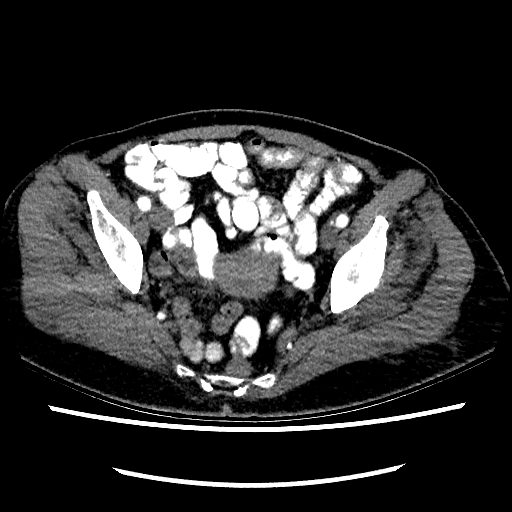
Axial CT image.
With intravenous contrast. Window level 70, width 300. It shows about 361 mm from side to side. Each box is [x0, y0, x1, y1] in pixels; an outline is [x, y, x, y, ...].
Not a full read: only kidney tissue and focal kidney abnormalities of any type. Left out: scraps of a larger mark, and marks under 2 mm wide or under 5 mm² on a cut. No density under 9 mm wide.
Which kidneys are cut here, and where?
No kidney is on this slice, which lies roughly 10 cm below the level of the kidneys.
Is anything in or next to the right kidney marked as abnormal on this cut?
No.
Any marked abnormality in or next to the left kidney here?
No.